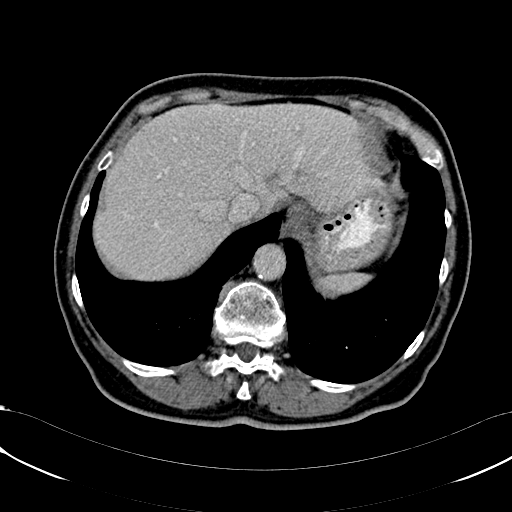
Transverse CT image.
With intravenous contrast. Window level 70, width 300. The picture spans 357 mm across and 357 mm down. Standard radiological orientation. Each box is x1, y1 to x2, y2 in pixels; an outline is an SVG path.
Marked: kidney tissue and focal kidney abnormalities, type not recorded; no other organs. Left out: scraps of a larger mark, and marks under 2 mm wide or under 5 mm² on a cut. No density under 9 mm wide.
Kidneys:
This slice is about 5 cm above the level of the kidneys and shows no kidney.